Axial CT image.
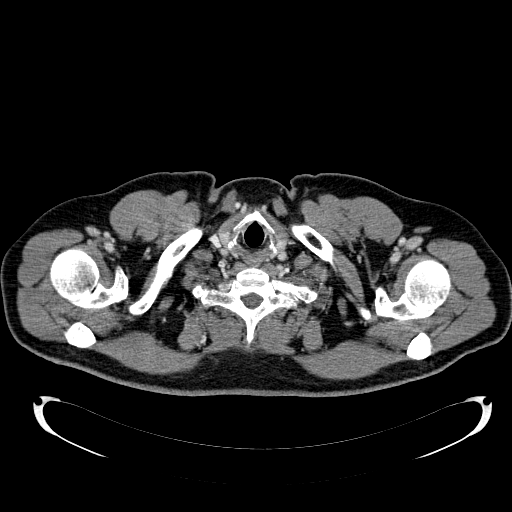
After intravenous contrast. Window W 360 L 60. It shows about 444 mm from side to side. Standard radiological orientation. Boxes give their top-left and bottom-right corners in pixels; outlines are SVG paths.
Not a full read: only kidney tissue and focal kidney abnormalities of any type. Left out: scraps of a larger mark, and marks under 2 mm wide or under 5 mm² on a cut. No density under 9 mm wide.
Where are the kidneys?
This slice is roughly 30 cm above the level of the kidneys and shows no kidney.
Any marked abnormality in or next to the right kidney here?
No.
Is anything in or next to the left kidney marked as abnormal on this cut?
No.